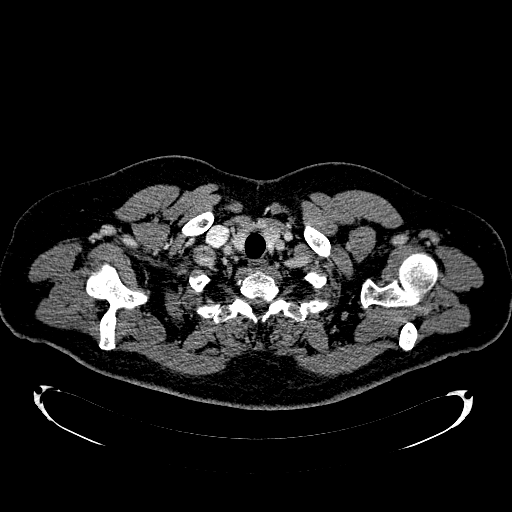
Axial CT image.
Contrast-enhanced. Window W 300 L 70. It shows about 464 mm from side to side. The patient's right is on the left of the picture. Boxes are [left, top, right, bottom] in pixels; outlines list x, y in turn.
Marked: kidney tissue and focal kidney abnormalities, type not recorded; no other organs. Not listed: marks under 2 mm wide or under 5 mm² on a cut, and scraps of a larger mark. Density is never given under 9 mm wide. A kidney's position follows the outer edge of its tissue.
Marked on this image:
No kidney is on this slice, which lies about 28 cm above the level of the kidneys.